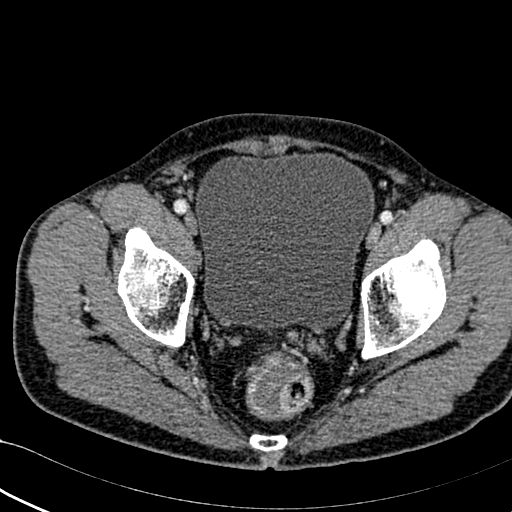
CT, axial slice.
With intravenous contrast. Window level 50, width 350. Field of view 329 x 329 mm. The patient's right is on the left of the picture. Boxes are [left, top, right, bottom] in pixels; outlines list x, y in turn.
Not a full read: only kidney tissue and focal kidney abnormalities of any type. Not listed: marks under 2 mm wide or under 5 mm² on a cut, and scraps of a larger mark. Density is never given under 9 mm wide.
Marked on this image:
No kidney is on this slice, which lies roughly 15 cm below the level of the kidney.